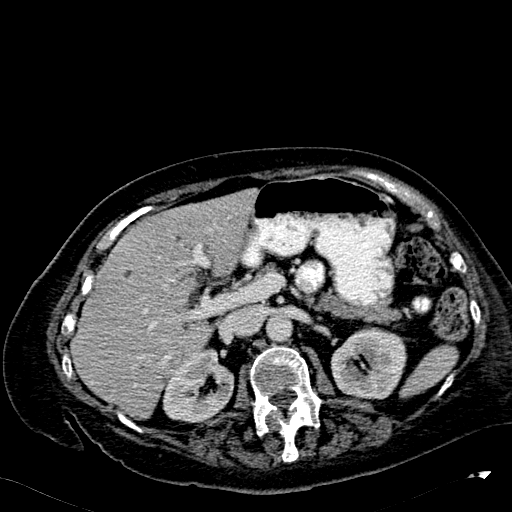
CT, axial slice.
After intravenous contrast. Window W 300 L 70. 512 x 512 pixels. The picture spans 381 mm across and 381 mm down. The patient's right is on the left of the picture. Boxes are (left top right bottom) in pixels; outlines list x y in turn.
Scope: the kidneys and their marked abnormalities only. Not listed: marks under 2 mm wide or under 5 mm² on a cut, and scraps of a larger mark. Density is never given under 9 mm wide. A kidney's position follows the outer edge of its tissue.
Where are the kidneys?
Right kidney tissue: outline (208 349 214 349 217 352 218 351 219 363 226 367 234 375 234 392 231 399 225 407 208 421 189 423 186 421 174 421 170 419 162 407 163 399 170 379 176 370 187 360). Left kidney tissue: outline (364 330 376 330 391 333 399 338 404 344 407 360 402 376 398 385 385 399 359 398 341 390 335 383 335 378 331 370 331 359 340 348 340 346 349 337); the slice crosses its upper third.
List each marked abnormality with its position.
No focal abnormality is marked in either kidney on this image.